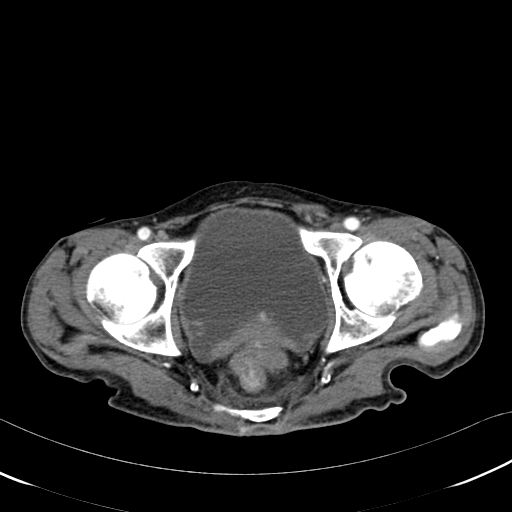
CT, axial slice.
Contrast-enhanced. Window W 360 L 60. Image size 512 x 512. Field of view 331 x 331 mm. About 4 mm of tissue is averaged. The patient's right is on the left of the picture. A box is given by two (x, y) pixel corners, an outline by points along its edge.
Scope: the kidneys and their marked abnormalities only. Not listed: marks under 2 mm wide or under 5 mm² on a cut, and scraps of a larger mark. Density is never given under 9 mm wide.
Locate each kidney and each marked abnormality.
This slice is roughly 18 cm below the level of the kidneys and shows no kidney.